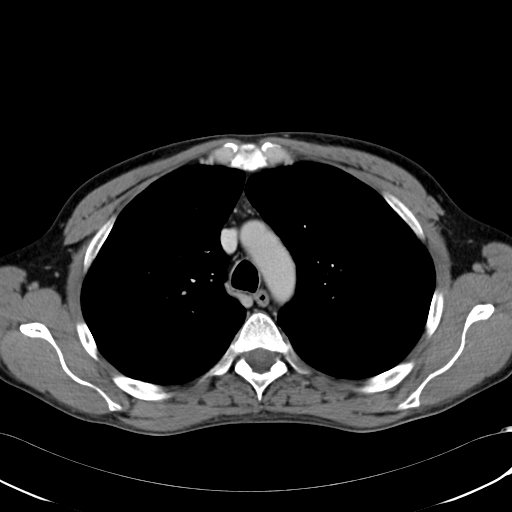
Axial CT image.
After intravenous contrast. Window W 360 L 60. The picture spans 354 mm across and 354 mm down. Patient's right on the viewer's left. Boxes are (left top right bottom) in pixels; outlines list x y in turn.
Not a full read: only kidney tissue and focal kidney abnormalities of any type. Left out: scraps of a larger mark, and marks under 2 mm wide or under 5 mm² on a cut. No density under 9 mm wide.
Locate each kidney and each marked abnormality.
The slice lies above the level of the kidneys, by roughly 22 cm; no kidney tissue is cut.